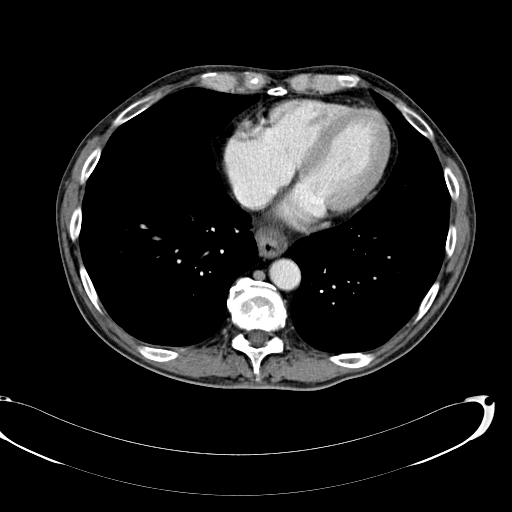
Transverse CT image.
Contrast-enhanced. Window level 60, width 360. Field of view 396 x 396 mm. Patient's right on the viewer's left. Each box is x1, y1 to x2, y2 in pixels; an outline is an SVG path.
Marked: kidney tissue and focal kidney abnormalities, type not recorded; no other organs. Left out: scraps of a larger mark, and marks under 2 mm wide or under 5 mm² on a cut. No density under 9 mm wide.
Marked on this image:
This slice is roughly 6 cm above the level of the kidney and shows no kidney.